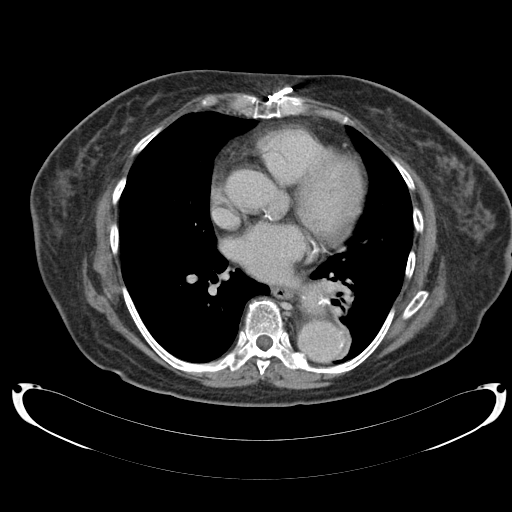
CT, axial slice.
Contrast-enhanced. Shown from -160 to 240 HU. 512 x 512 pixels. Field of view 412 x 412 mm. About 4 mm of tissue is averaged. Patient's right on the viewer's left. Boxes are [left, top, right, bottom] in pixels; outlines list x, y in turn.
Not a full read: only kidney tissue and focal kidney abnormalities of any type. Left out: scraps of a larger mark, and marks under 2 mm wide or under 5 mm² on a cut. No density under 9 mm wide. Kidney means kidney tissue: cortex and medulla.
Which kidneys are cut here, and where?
No kidney is on this slice, which lies roughly 11 cm above the level of the kidneys.
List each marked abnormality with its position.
None.